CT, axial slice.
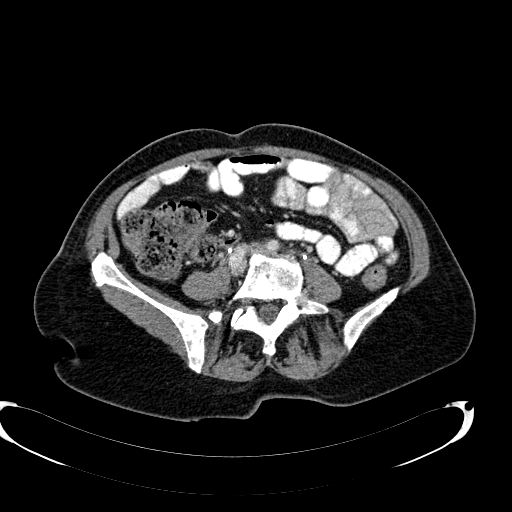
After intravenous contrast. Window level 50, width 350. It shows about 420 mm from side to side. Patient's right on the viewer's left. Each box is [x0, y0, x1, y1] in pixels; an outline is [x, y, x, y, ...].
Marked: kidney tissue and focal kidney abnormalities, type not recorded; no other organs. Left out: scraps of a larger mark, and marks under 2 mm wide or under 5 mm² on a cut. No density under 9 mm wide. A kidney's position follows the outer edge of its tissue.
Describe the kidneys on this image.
No kidney is on this slice, which lies roughly 5 cm below the level of the kidneys.